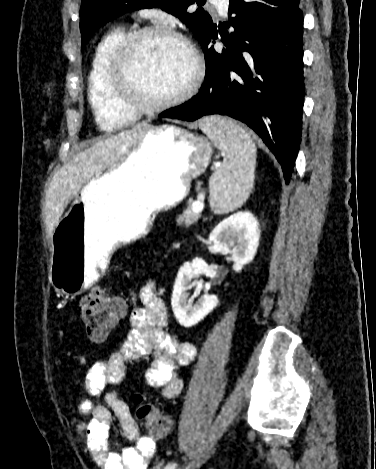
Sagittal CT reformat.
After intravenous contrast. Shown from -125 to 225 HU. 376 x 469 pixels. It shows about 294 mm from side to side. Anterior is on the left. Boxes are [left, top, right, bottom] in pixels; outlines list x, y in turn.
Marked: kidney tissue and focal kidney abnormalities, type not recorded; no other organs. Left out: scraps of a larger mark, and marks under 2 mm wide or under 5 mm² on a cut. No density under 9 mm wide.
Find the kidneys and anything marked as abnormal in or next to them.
Left kidney tissue: in two parts, outline [186, 263, 197, 268, 197, 272, 193, 274, 192, 283, 186, 292, 188, 296, 191, 299, 195, 295, 194, 291, 200, 291, 207, 296, 216, 295, 217, 297, 217, 305, 206, 316, 204, 316, 190, 326, 185, 326, 180, 323, 175, 317, 175, 313, 172, 308, 172, 290, 174, 281, 179, 274, 180, 270] and outline [241, 211, 251, 212, 258, 220, 259, 236, 255, 255, 252, 260, 247, 264, 238, 265, 236, 261, 229, 259, 231, 255, 230, 254, 217, 253, 210, 249, 209, 237, 215, 227, 223, 220].
No focal abnormality is marked in the left kidney on this image.